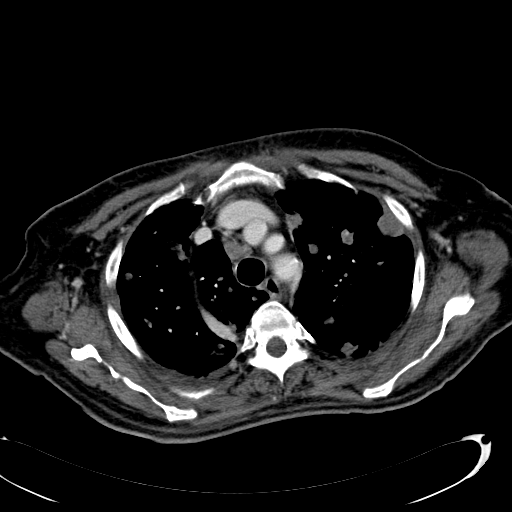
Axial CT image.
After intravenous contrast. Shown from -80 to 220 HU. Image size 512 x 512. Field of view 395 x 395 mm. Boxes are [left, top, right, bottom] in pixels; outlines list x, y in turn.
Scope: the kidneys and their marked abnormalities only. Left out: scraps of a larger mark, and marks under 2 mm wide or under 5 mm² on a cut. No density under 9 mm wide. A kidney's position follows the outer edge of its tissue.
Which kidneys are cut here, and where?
This slice is roughly 20 cm above the level of the kidneys and shows no kidney.
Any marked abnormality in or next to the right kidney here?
No.
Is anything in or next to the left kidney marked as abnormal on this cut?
No.